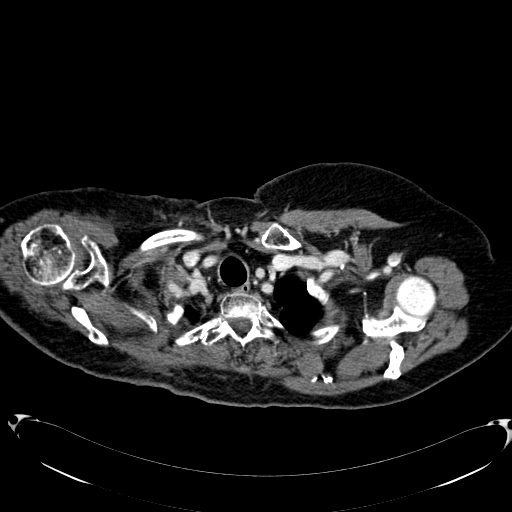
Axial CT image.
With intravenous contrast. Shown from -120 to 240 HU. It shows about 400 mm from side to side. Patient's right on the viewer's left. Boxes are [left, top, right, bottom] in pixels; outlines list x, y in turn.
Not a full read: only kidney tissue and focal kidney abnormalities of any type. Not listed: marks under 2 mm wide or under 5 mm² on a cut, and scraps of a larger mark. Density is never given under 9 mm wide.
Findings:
The slice lies above the level of the kidneys, by about 24 cm; no kidney tissue is cut.